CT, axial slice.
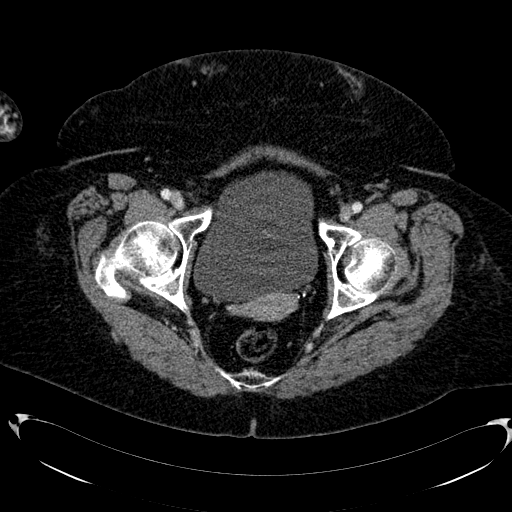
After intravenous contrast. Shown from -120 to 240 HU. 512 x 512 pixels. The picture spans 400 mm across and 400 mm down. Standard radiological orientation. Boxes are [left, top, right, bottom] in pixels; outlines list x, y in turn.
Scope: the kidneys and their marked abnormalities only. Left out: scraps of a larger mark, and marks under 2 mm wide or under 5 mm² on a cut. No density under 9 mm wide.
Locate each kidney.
The slice lies below the level of the kidneys, by about 13 cm; no kidney tissue is cut.
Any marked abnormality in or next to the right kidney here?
No.
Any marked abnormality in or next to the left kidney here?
No.